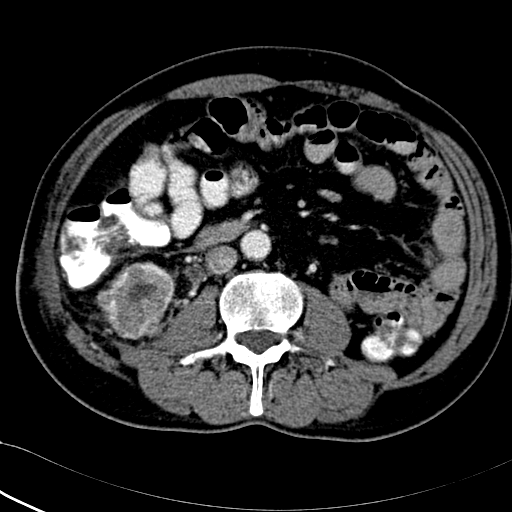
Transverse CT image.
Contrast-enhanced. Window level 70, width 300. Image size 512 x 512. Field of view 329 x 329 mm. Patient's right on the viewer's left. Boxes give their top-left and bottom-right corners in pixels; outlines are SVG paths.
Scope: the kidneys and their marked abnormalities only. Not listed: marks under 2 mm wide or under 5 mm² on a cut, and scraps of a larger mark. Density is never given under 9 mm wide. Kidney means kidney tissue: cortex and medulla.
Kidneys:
Right kidney tissue: in two parts, x1=109 y1=265 x2=132 y2=294 and outline M140 263L157 264L162 271L170 274L172 276L174 282V292L173 296L172 295L171 296L167 307L164 305L166 296L170 294V289L172 285L169 284L170 282L169 280L166 278H163L161 275H159L155 272L145 268L134 267L135 264Z, at the level of its lower third. No left kidney on this image.
Lesion of the right kidney, posterior part, 48 x 45 mm, outline M131 267H143L156 272L162 275L164 278L169 279V283L172 284L170 295L166 297L164 304L166 309L163 312V317L150 329L146 330L144 333H141V336L127 339L120 335L113 325L115 321L114 315L116 314V306L113 303H112L109 306L103 307L100 305V298L98 296H100L104 292H113L117 289L116 288L121 286L127 278V274Z; about 60 HU inside, darker than the nearby kidney tissue (about 115 HU).